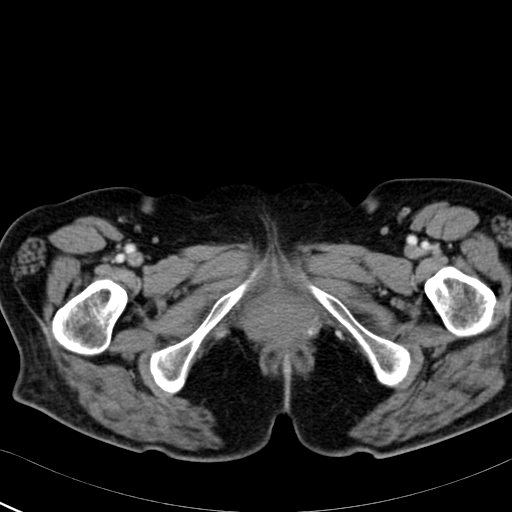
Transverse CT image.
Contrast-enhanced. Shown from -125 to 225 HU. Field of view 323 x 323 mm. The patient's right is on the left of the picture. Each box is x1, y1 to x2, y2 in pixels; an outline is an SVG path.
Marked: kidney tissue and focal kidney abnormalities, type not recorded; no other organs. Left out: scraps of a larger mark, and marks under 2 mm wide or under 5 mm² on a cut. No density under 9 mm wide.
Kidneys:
The slice lies below the level of the kidneys, by roughly 20 cm; no kidney tissue is cut.